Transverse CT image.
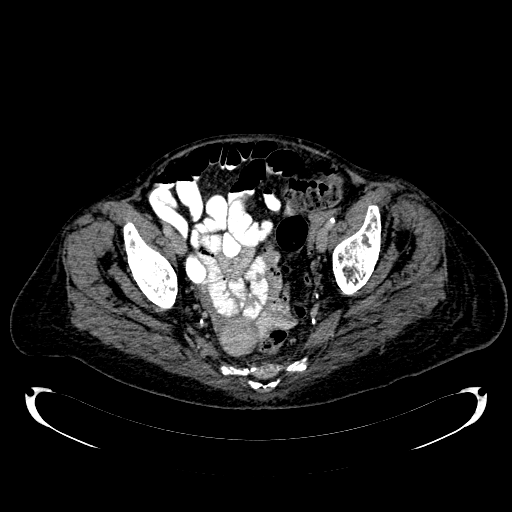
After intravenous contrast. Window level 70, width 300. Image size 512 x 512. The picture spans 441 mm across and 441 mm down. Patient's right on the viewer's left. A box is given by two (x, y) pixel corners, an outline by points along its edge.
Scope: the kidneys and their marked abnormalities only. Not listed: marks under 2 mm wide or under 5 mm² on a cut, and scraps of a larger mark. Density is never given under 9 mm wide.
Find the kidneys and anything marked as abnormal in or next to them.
This slice is about 7 cm below the level of the kidneys and shows no kidney.